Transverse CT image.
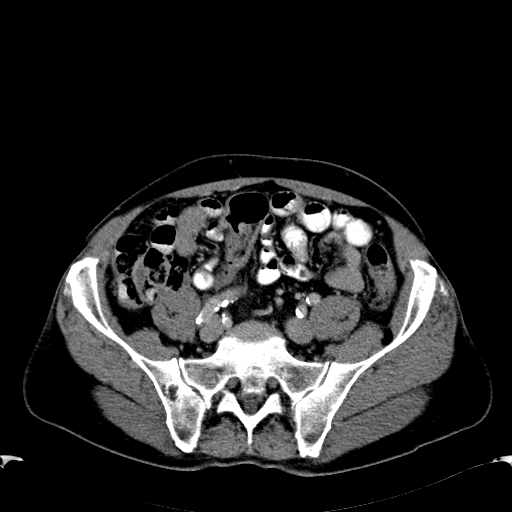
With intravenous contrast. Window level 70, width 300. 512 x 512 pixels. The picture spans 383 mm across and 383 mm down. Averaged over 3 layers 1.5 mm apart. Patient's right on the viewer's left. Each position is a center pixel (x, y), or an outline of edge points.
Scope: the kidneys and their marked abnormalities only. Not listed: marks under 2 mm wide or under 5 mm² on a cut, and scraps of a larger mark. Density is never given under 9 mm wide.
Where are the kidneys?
No kidney is on this slice, which lies roughly 7 cm below the level of the kidneys.
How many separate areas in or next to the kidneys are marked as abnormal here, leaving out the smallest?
None.